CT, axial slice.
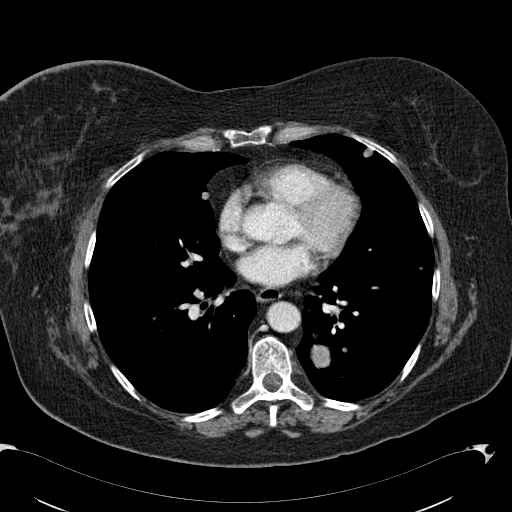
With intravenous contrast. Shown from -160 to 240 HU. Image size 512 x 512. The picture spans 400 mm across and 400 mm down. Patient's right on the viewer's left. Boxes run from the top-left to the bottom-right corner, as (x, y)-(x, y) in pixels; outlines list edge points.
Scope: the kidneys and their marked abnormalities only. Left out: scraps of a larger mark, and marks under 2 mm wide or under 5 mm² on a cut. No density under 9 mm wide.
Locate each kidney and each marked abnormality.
The slice lies above the level of the kidneys, by about 9 cm; no kidney tissue is cut.